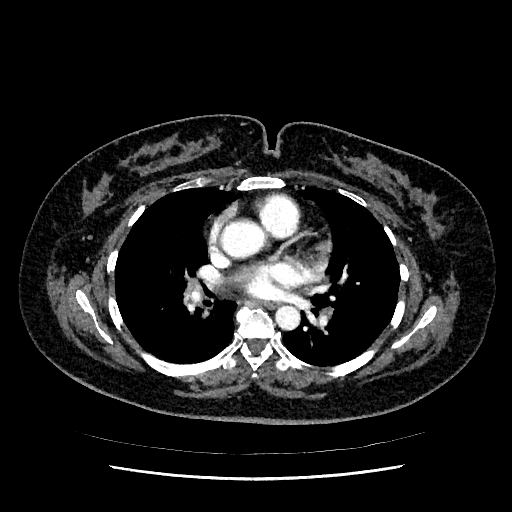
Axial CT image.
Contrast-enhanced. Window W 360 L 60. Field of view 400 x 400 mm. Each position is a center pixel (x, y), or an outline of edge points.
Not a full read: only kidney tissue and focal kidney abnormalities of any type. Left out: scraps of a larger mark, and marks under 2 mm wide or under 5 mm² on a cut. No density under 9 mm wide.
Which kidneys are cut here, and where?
This slice is roughly 12 cm above the level of the kidneys and shows no kidney.
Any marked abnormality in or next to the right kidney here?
No.
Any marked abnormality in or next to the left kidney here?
No.